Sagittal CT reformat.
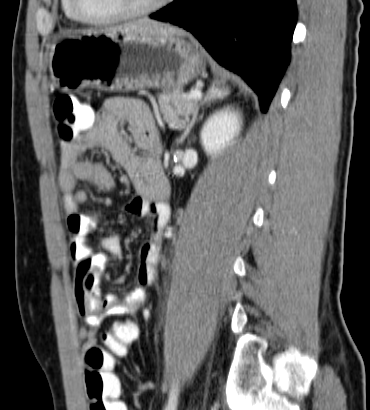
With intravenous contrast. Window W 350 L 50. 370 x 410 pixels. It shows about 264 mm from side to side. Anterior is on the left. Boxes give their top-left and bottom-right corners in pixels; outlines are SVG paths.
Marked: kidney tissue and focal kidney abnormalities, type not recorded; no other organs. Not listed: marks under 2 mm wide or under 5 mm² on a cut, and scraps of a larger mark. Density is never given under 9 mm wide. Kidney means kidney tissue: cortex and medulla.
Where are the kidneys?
Left kidney x1=199 y1=109 x2=242 y2=157.
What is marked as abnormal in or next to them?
No abnormality is recorded in the left kidney on this cut.